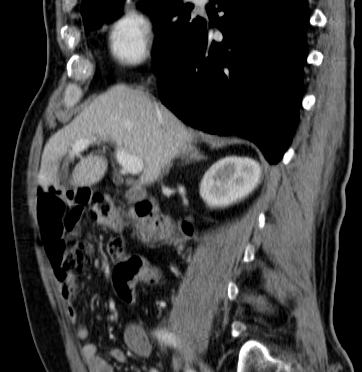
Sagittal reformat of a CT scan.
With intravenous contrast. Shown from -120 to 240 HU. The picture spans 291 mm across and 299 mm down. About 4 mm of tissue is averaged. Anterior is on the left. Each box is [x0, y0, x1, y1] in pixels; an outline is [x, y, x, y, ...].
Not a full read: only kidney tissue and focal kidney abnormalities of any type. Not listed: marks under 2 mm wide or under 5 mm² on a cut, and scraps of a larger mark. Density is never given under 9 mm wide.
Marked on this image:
Right kidney [198, 153, 264, 211].
The right kidney shows no marked lesion here.